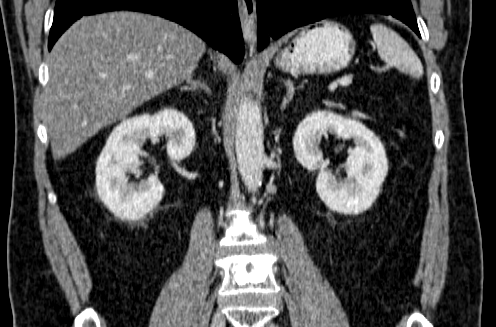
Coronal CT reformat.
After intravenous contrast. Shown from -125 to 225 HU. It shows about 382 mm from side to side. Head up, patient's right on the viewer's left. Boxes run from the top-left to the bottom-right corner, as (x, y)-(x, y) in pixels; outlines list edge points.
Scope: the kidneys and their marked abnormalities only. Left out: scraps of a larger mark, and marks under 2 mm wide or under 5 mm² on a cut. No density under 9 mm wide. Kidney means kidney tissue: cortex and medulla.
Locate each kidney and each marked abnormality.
Right kidney (93, 107)-(198, 226). The left renal parenchyma is at (291, 109)-(390, 214).
No focal abnormality is marked in either kidney on this image.